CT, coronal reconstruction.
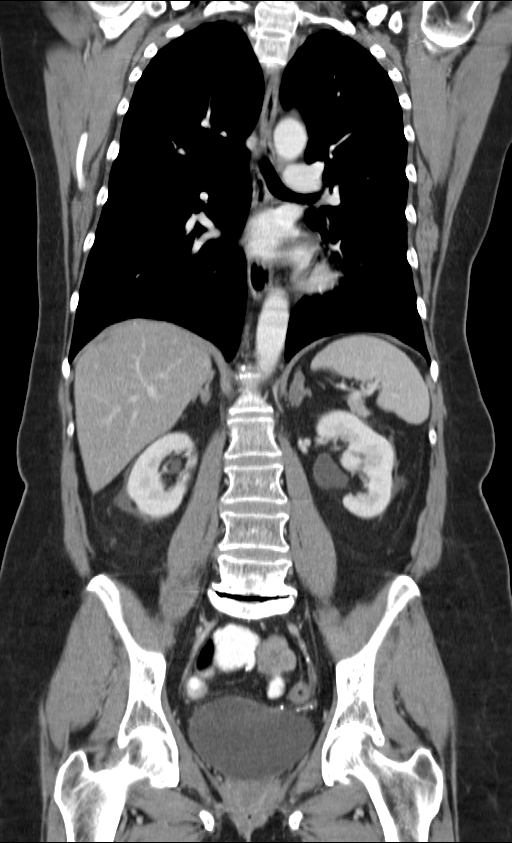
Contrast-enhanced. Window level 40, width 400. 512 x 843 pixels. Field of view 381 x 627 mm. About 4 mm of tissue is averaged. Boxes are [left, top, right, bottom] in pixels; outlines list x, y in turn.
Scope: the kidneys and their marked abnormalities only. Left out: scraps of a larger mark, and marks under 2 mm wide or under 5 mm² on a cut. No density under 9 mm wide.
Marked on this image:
The right renal parenchyma is at [126, 431, 195, 519]. Left kidney [315, 408, 396, 521].
No focal abnormality is marked in either kidney on this image.